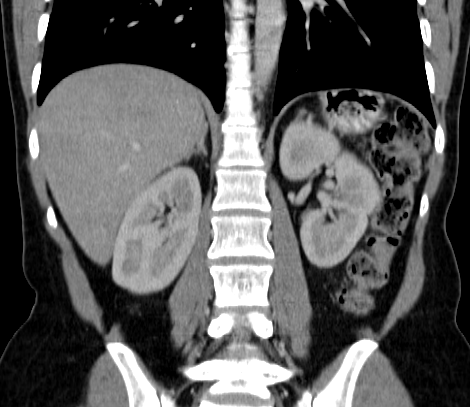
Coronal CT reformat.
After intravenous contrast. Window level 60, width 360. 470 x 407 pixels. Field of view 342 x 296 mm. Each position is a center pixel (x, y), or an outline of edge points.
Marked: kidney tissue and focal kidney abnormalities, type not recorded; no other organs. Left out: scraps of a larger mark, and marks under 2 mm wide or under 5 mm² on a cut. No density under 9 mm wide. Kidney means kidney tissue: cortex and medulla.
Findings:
Right kidney tissue: outline (181, 166) (188, 166) (196, 172) (202, 192) (201, 214) (198, 220) (197, 241) (188, 260) (183, 266) (178, 276) (166, 288) (150, 295) (135, 294) (125, 291) (119, 287) (112, 278) (114, 244) (119, 232) (119, 226) (125, 215) (125, 211) (149, 184) (167, 171). Left kidney tissue: outline (294, 121) (314, 123) (333, 134) (335, 136) (337, 143) (344, 152) (357, 160) (365, 163) (365, 166) (374, 176) (377, 190) (384, 199) (369, 216) (370, 217) (365, 232) (356, 247) (341, 264) (336, 264) (333, 268) (318, 268) (314, 264) (311, 264) (301, 244) (300, 226) (304, 215) (306, 215) (313, 209) (320, 208) (324, 211) (326, 223) (329, 223) (333, 216) (342, 209) (342, 208) (336, 204) (333, 195) (334, 188) (338, 182) (335, 167) (330, 163) (322, 163) (311, 176) (302, 181) (292, 181) (284, 176) (279, 161) (280, 149) (284, 139) (285, 131) (288, 126).
No focal lesion is recorded in either kidney on this cut.